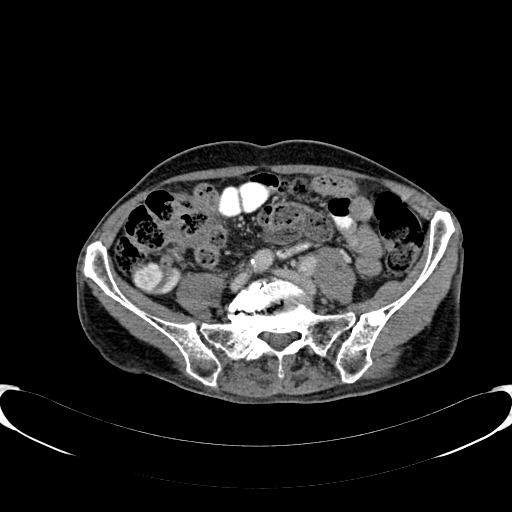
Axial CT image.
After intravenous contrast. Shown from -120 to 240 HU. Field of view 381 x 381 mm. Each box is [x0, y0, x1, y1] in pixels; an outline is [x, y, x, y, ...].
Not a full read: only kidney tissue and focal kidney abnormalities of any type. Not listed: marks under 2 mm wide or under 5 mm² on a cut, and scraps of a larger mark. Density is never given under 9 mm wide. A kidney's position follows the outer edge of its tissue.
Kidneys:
This slice is roughly 3 cm below the level of the kidneys and shows no kidney.